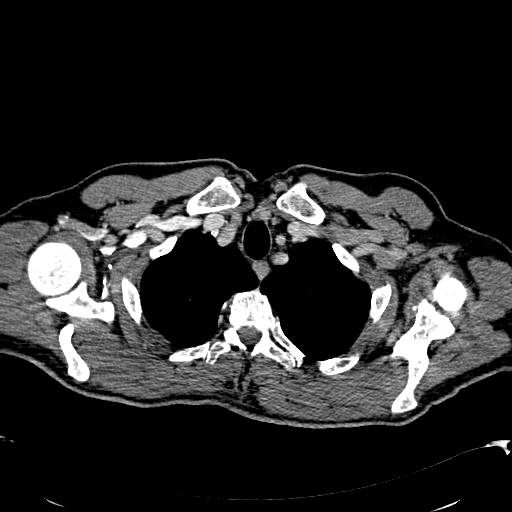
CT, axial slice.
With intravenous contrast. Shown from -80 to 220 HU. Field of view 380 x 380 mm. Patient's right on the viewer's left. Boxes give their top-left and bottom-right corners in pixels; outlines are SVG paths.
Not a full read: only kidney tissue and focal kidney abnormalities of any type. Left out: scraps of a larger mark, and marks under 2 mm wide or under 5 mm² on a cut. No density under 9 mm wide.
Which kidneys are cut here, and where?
No kidney is on this slice, which lies roughly 23 cm above the level of the kidneys.
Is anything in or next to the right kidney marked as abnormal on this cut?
No.
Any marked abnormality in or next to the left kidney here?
No.